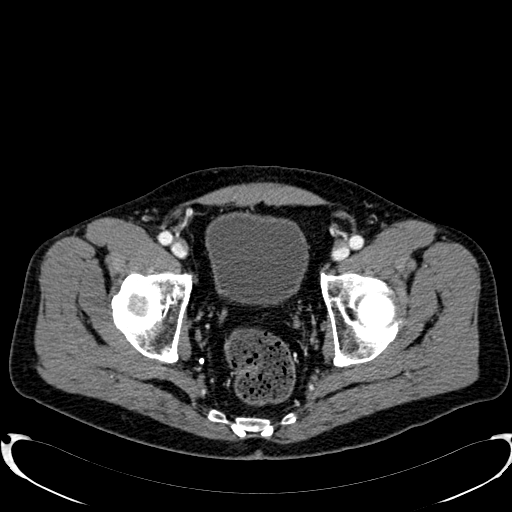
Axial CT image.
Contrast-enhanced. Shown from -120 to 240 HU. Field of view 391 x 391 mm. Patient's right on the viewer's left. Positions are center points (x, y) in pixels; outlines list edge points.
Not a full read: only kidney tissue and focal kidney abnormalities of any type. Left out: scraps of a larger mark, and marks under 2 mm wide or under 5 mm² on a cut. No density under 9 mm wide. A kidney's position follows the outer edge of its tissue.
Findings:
No kidney is on this slice, which lies about 14 cm below the level of the kidney.